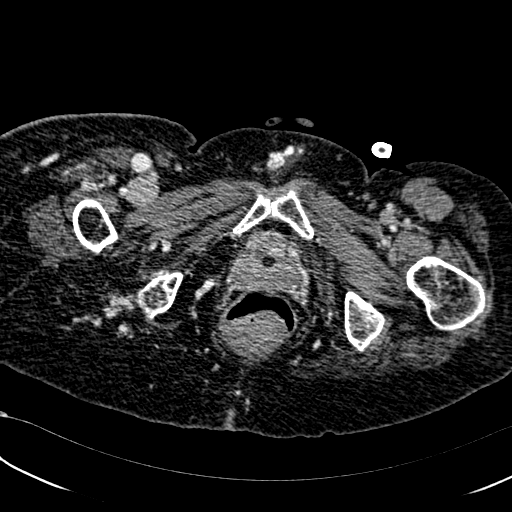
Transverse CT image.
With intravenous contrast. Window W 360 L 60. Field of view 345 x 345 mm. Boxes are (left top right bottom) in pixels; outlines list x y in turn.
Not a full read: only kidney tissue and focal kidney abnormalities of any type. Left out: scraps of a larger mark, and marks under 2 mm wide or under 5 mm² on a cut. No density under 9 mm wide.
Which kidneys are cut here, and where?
The slice lies below the level of the kidney, by roughly 21 cm; no kidney tissue is cut.
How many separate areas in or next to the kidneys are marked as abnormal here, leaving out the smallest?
None.